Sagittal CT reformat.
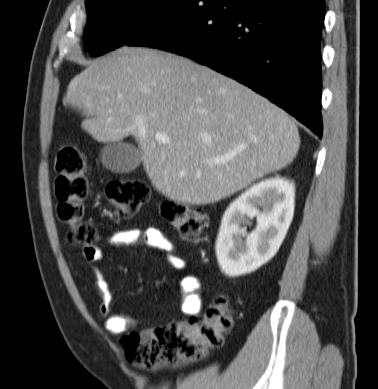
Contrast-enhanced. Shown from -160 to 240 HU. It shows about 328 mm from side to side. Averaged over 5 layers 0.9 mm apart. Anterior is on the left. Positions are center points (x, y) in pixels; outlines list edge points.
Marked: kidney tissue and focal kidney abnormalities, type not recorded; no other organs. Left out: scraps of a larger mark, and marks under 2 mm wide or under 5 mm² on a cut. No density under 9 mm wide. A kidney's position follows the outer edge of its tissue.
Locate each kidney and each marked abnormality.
Right kidney tissue: outline (270, 177) (286, 178) (292, 180) (295, 184) (294, 213) (288, 232) (277, 254) (270, 261) (249, 274) (230, 277) (222, 272) (216, 259) (215, 242) (219, 232) (222, 217) (229, 204) (240, 194) (254, 184).
No focal lesion is recorded in the right kidney on this cut.